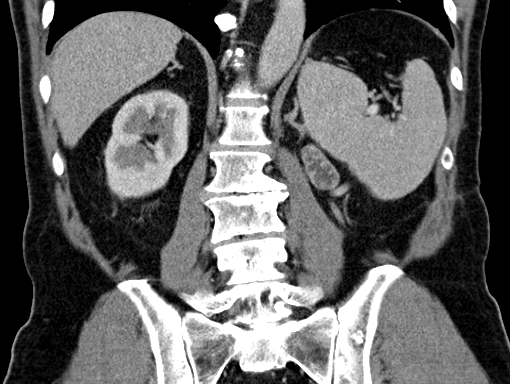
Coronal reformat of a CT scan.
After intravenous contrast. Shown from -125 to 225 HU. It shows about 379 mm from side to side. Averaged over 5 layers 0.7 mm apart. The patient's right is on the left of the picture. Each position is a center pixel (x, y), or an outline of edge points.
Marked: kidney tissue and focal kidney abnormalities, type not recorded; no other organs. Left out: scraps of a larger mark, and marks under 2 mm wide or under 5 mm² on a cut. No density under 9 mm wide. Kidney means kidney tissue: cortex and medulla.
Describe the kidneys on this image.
Right kidney tissue: outline (150, 91) (169, 91) (176, 93) (183, 98) (184, 101) (187, 103) (187, 150) (179, 163) (172, 168) (169, 177) (162, 188) (144, 196) (122, 198) (114, 193) (108, 184) (106, 167) (106, 148) (108, 142) (113, 135) (113, 125) (115, 118) (122, 107) (138, 94) (147, 93). The left kidney is not seen on this cut.
No abnormality is recorded in the right kidney on this cut.